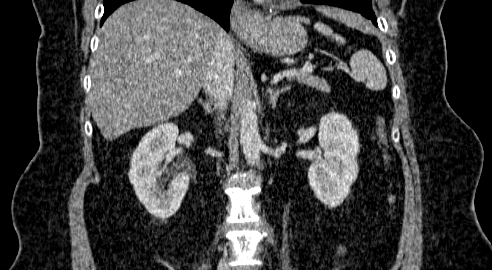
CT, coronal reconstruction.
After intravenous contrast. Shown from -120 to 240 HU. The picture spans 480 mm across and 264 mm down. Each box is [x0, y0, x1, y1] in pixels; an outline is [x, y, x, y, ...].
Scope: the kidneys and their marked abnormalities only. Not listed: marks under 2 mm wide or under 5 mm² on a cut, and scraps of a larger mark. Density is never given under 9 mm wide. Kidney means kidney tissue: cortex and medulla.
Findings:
Right kidney [127, 121, 191, 220]. Left kidney [307, 112, 360, 208].
No focal abnormality is marked in either kidney on this image.